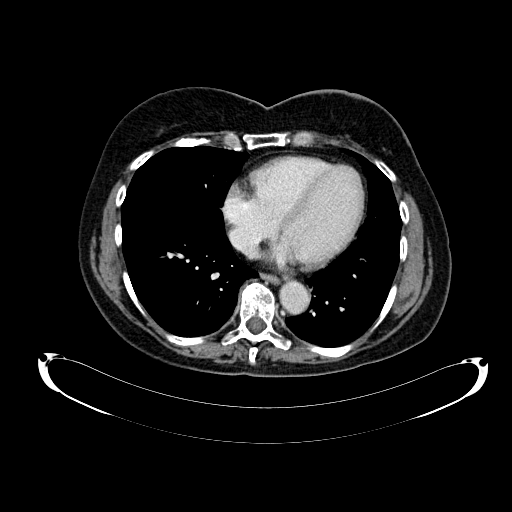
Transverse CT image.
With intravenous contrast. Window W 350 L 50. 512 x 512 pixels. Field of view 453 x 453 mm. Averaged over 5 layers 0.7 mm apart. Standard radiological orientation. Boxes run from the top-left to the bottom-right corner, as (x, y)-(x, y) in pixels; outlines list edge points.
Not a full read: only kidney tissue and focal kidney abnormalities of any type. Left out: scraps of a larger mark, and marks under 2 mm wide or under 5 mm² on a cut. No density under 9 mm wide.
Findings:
No kidney is on this slice, which lies roughly 9 cm above the level of the kidneys.